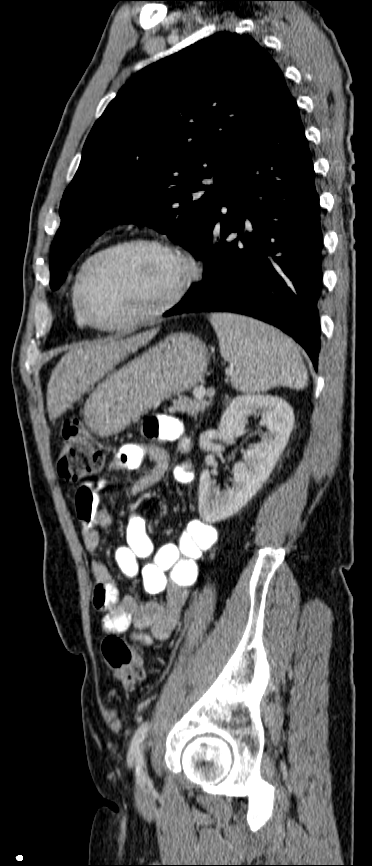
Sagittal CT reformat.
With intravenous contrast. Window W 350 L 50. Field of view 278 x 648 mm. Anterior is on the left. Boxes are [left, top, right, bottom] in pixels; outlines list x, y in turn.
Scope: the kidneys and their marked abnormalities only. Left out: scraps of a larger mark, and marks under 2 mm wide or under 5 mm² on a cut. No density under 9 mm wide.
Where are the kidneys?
Left kidney tissue: [196, 393, 296, 523].
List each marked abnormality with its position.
No focal lesion is recorded in the left kidney on this cut.